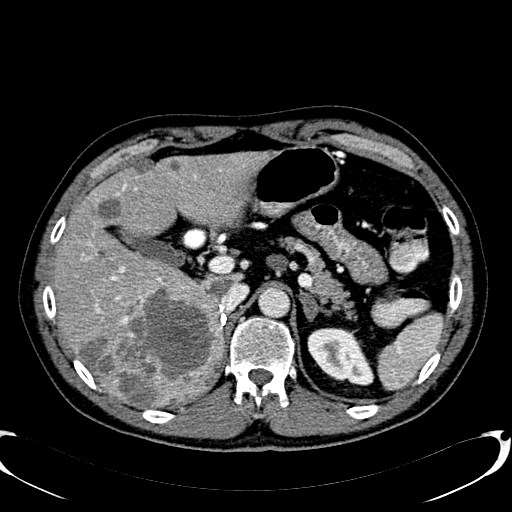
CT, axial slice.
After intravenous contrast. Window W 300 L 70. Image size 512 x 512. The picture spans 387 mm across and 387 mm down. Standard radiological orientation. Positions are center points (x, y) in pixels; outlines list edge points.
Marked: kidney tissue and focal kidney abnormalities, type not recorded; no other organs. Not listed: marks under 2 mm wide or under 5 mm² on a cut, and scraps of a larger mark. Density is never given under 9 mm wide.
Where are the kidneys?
The right kidney is not seen on this cut. Left kidney tissue: outline (325, 328) (344, 329) (345, 331) (351, 332) (356, 337) (359, 341) (361, 350) (363, 351) (365, 358) (368, 361) (370, 368) (372, 369) (373, 381) (370, 384) (359, 385) (352, 384) (347, 380) (336, 380) (335, 378) (329, 376) (320, 368) (320, 366) (316, 363) (314, 357) (311, 355) (310, 350) (308, 349) (308, 337) (315, 331), cut through its upper pole.
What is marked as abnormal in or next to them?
No focal abnormality is marked in the left kidney on this image.